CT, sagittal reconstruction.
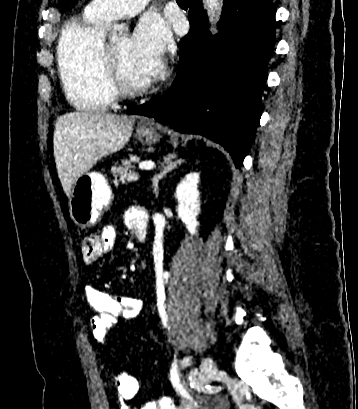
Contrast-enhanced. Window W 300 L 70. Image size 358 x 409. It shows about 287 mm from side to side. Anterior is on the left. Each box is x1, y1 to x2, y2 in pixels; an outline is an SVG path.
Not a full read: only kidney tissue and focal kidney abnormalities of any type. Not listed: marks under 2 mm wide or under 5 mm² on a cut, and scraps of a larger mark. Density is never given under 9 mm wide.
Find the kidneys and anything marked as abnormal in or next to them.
The left renal parenchyma is at x1=174 y1=171 x2=203 y2=235.
No focal abnormality is marked in the left kidney on this image.